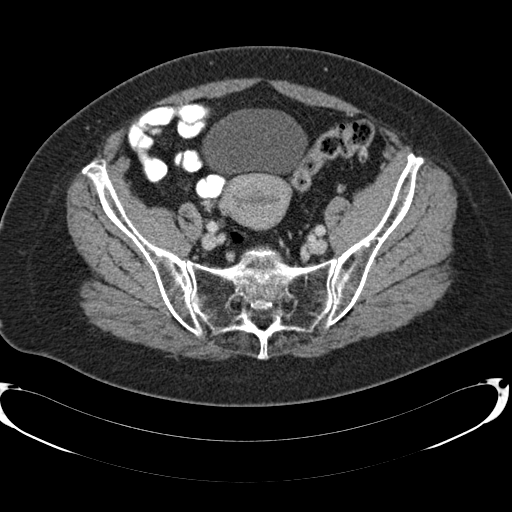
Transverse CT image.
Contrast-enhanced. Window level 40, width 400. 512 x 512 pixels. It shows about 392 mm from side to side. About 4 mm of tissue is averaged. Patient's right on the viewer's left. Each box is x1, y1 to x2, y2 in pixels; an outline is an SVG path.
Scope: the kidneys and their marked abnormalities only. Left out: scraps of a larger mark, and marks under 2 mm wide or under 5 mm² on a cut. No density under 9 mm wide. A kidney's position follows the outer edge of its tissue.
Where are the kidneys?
No kidney is on this slice, which lies about 9 cm below the level of the kidneys.
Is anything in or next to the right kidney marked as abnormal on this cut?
No.
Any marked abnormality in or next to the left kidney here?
No.